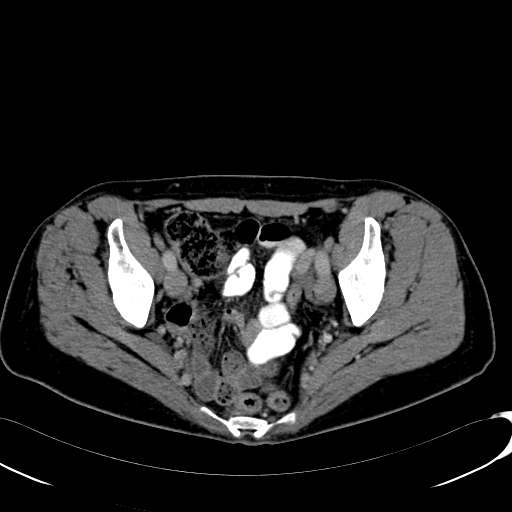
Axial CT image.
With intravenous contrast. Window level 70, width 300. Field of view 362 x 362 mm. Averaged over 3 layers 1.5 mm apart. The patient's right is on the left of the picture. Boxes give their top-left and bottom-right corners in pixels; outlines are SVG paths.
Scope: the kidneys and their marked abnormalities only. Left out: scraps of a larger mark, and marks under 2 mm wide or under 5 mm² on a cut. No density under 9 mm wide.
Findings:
This slice is about 15 cm below the level of the kidneys and shows no kidney.